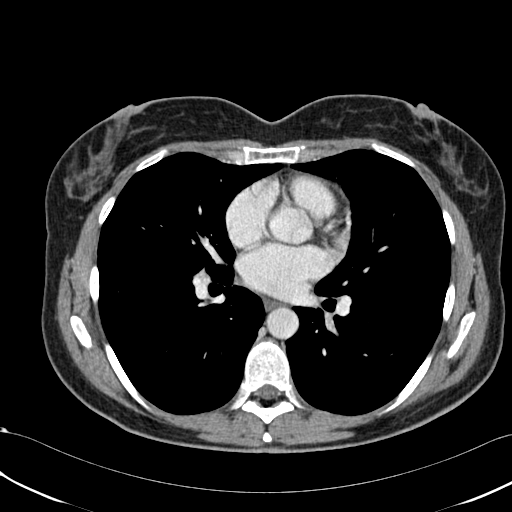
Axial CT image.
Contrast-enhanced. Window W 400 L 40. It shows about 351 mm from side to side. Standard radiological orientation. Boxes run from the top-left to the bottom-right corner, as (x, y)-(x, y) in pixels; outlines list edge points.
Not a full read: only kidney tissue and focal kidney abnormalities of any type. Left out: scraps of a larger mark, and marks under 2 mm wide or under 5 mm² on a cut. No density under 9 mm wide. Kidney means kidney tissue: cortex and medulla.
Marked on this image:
This slice is roughly 10 cm above the level of the kidneys and shows no kidney.